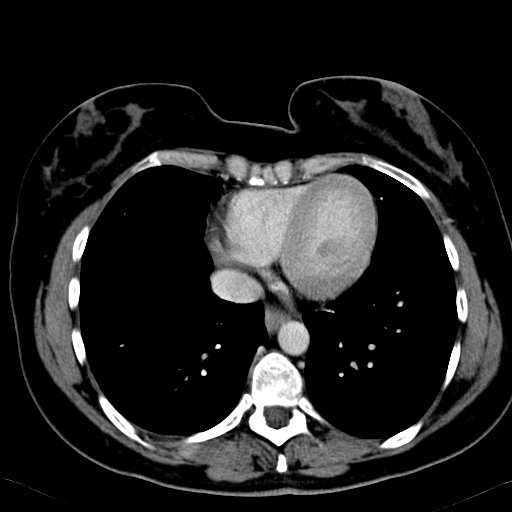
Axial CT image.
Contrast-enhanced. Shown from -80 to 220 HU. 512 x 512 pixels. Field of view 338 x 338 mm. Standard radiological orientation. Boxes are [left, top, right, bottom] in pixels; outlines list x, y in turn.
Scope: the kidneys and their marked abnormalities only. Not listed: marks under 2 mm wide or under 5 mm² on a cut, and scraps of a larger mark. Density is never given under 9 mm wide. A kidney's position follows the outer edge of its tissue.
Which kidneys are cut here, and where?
No kidney is on this slice, which lies roughly 5 cm above the level of the kidneys.
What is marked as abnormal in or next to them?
None.